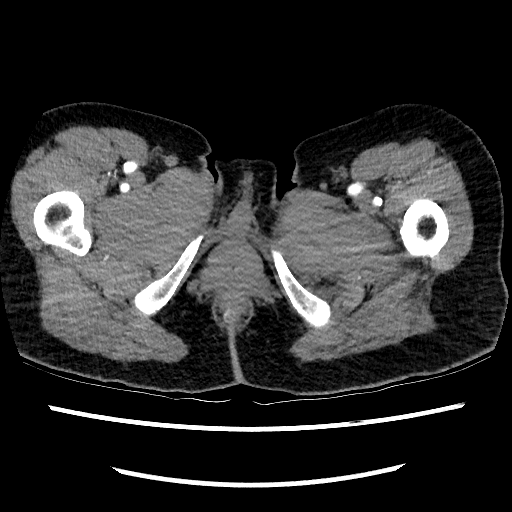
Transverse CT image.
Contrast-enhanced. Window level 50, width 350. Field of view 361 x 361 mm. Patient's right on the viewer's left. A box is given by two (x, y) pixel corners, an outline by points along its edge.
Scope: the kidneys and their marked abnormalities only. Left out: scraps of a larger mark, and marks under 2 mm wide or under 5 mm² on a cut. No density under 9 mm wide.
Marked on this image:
This slice is roughly 20 cm below the level of the kidneys and shows no kidney.